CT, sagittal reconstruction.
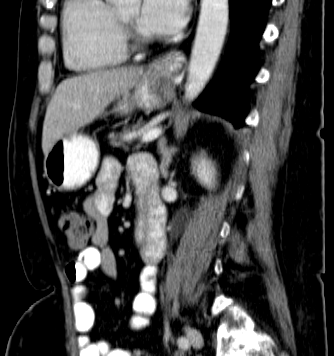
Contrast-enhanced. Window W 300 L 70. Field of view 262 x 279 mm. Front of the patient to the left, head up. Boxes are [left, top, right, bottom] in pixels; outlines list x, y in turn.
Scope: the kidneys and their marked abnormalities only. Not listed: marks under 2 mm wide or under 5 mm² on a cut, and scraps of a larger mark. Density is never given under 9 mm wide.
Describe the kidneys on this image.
Left kidney [189, 153, 220, 190].
No focal abnormality is marked in the left kidney on this image.